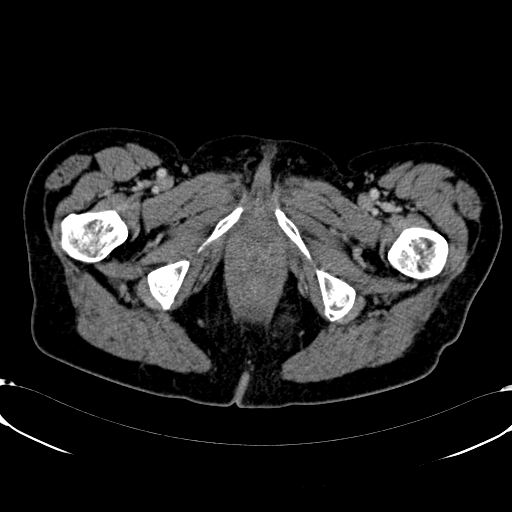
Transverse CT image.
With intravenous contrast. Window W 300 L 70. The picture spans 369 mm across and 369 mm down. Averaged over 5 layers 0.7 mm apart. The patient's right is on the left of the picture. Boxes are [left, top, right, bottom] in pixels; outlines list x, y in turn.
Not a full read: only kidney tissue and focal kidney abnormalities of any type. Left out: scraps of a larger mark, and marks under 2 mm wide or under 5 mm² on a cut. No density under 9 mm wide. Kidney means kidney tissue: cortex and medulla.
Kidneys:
No kidney is on this slice, which lies roughly 21 cm below the level of the kidneys.